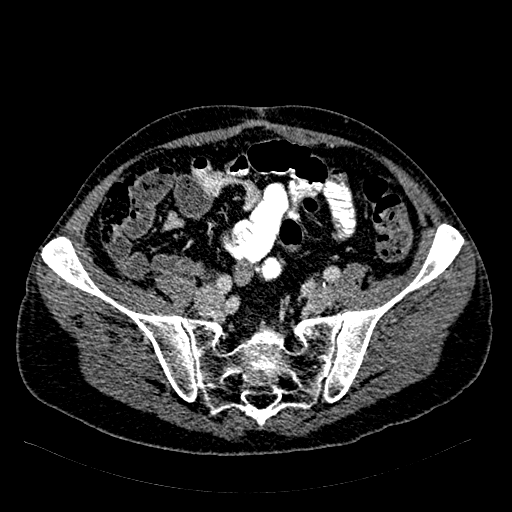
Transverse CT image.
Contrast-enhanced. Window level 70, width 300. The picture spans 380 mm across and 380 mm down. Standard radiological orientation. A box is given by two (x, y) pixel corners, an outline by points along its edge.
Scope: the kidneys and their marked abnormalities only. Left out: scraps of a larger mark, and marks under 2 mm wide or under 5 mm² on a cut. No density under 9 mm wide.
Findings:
The slice lies below the level of the kidneys, by about 7 cm; no kidney tissue is cut.